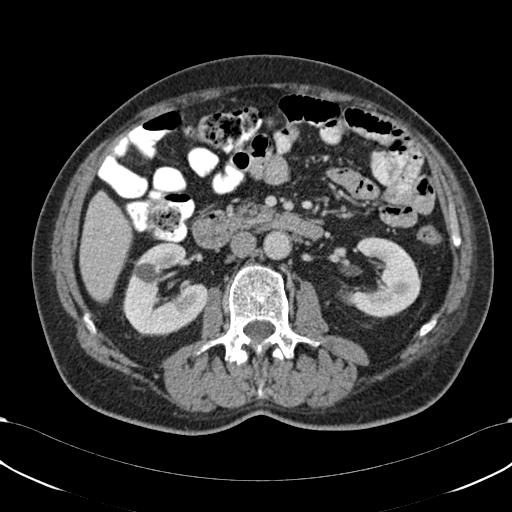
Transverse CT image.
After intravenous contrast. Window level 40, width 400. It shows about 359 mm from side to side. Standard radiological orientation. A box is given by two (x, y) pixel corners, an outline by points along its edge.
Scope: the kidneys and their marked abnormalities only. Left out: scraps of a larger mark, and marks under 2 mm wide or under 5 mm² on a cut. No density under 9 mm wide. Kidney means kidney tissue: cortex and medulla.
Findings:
Right kidney tissue: in two parts, outline (134, 275) (148, 283) (154, 282) (156, 280) (158, 281) (157, 294) (155, 295) (154, 302) (155, 309) (162, 307) (163, 305) (172, 301) (188, 285) (203, 285) (207, 290) (207, 302) (205, 303) (200, 314) (193, 321) (189, 322) (185, 327) (182, 327) (177, 331) (165, 335) (143, 334) (142, 332) (138, 331) (136, 328) (133, 327) (130, 320) (127, 318) (126, 312) (124, 311) (124, 302) (126, 301) (128, 285) (130, 284) (131, 277) and outline (160, 244) (180, 245) (181, 247) (184, 248) (185, 257) (183, 261) (179, 262) (178, 264) (174, 265) (173, 267) (168, 268) (167, 270) (165, 270) (158, 275) (156, 269) (152, 264) (142, 263) (138, 265) (137, 261) (143, 256) (145, 252) (149, 251) (151, 248) (156, 247) (157, 245); the slice crosses its middle third. Left kidney (337, 236)-(423, 319), at the level of its middle third.
Focal lesion of the right kidney, anterolateral part, 17 x 14 mm, at (133, 262)-(159, 284); mean about 15 HU, close to water in density.
No focal abnormality is marked in the left kidney on this image.